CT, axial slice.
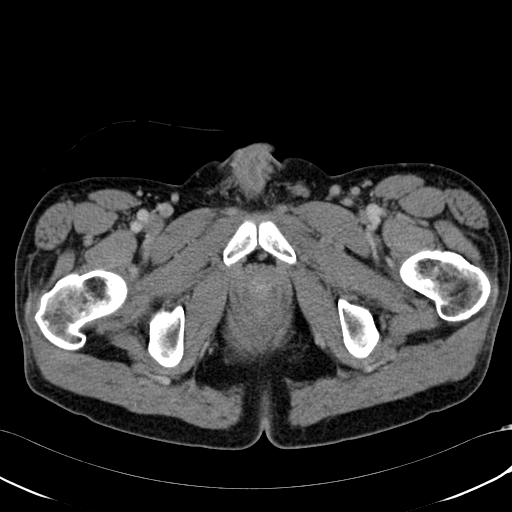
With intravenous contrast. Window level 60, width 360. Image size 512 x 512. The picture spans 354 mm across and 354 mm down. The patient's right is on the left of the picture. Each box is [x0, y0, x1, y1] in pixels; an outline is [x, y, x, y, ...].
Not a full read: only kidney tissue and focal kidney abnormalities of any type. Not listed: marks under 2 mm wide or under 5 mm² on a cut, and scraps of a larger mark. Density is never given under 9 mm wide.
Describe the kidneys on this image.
The slice lies below the level of the kidneys, by about 20 cm; no kidney tissue is cut.